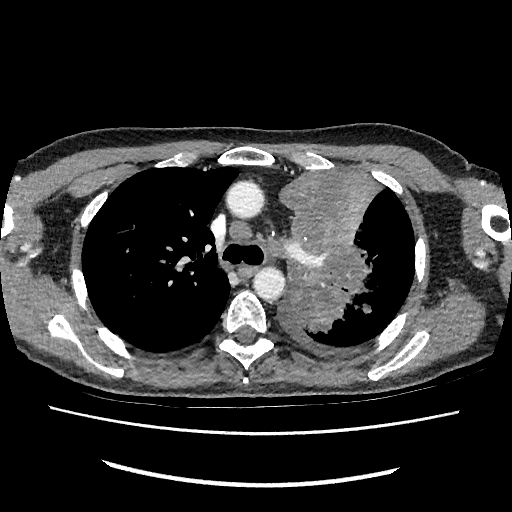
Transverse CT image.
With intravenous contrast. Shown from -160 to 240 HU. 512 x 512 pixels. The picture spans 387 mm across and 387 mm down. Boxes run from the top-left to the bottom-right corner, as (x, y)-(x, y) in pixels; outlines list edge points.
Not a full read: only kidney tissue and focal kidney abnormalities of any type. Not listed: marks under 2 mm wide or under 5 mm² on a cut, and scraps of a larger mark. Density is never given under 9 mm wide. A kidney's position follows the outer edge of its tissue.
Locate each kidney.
The slice lies above the level of the kidney, by roughly 19 cm; no kidney tissue is cut.
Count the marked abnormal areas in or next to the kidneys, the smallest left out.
None.